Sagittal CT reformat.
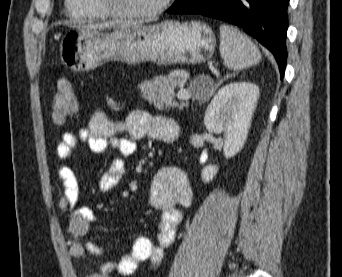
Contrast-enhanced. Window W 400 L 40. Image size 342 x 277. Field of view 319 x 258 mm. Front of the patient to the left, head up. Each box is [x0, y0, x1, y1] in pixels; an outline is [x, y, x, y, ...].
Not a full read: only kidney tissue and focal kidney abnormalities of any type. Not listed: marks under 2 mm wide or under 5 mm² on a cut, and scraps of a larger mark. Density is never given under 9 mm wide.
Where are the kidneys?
Left kidney tissue: in two parts, outline [209, 166, 215, 166, 217, 169, 216, 174, 214, 175, 212, 180, 206, 182, 204, 180, 202, 180, 203, 169, 206, 169] and outline [236, 82, 251, 82, 253, 84, 256, 84, 259, 90, 259, 95, 253, 112, 246, 140, 234, 156, 226, 158, 226, 140, 221, 134, 214, 134, 212, 132, 209, 132, 205, 124, 205, 115, 214, 99, 214, 95, 218, 93, 222, 87, 225, 87, 228, 84, 234, 84].
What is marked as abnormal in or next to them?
No focal abnormality is recorded in the left kidney on this cut.